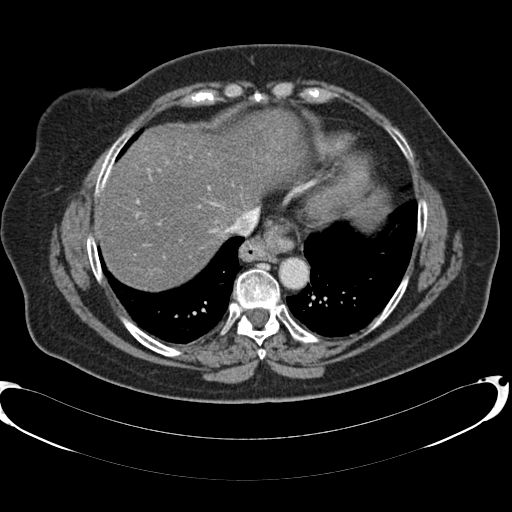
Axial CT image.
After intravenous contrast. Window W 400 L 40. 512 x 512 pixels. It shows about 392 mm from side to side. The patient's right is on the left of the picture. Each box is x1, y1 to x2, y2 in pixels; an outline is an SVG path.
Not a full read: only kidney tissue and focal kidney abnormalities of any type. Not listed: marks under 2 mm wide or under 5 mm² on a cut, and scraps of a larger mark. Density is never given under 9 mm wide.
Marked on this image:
This slice is roughly 7 cm above the level of the kidneys and shows no kidney.